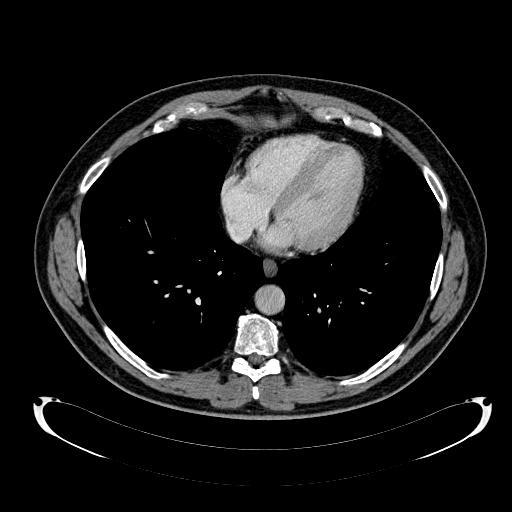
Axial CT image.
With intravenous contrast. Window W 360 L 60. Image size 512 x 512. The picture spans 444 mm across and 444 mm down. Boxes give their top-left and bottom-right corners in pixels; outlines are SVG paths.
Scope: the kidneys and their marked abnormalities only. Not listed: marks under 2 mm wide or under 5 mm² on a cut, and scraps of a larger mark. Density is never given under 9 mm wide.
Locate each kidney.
The slice lies above the level of the kidneys, by roughly 10 cm; no kidney tissue is cut.
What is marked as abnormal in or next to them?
None.